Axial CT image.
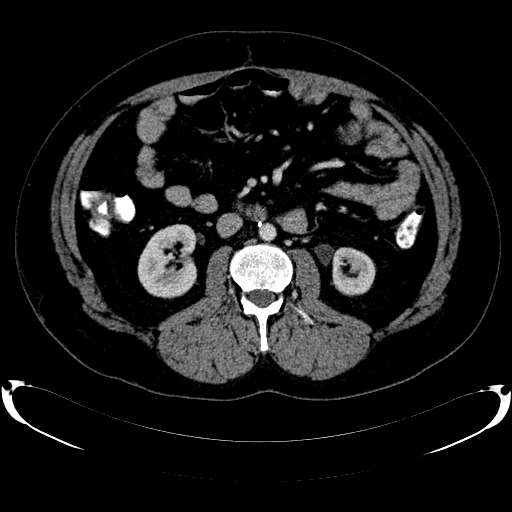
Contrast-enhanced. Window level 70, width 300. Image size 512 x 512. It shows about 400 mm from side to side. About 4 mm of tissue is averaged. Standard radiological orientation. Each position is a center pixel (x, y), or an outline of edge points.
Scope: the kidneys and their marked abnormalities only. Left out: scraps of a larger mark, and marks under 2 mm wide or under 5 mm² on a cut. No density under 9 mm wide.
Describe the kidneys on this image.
Right kidney tissue: outline (177, 224) (189, 226) (196, 236) (195, 248) (189, 254) (189, 256) (191, 257) (196, 268) (195, 283) (186, 293) (181, 294) (180, 296) (172, 298) (157, 297) (154, 294) (148, 292) (143, 287) (140, 280) (140, 276) (138, 275) (138, 264) (140, 263) (140, 257) (142, 252) (145, 249) (147, 243) (150, 241) (150, 239) (160, 230). Left kidney tissue: outline (342, 247) (351, 247) (355, 248) (358, 251) (364, 252) (374, 262) (375, 280) (369, 292) (359, 294) (358, 296) (348, 296) (347, 294) (344, 294) (335, 288) (333, 284) (334, 253) (338, 248), cut through its lower pole.
No focal lesion is recorded in either kidney on this cut.